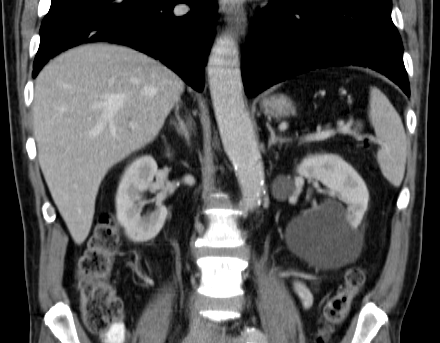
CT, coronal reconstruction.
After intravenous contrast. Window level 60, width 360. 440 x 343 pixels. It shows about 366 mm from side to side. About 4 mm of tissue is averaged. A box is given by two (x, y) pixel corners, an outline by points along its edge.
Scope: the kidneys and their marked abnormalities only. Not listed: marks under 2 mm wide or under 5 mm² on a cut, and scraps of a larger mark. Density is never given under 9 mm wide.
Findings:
Right kidney tissue: outline (145, 155) (150, 155) (154, 158) (157, 164) (157, 171) (152, 185) (142, 196) (140, 206) (143, 212) (140, 214) (144, 217) (149, 217) (156, 206) (163, 205) (167, 208) (167, 216) (163, 226) (156, 236) (152, 240) (147, 242) (140, 242) (130, 239) (120, 225) (116, 210) (116, 200) (120, 178) (130, 164) (134, 162) (138, 157). Left kidney tissue: outline (318, 153) (327, 153) (340, 156) (346, 162) (351, 164) (356, 172) (362, 178) (368, 190) (368, 203) (366, 211) (358, 228) (354, 227) (346, 218) (346, 212) (344, 211) (345, 203) (343, 201) (343, 196) (341, 193) (331, 190) (317, 178) (309, 175) (297, 174) (296, 170) (298, 166) (305, 158).
- Focal abnormality of the left kidney, medial part, 2.4 x 2.0 cm, at (269, 174)-(297, 203); separate from the kidney tissue on this cut, joined to it elsewhere; attenuation near 15 HU, near water density.
- 6.6 x 6.0 cm focal abnormality of the left kidney, outline (328, 198) (337, 200) (341, 203) (341, 205) (344, 206) (347, 219) (355, 227) (364, 231) (364, 240) (362, 252) (359, 258) (351, 264) (338, 269) (323, 271) (314, 269) (293, 254) (285, 243) (285, 236) (289, 222) (293, 218) (298, 216) (305, 210) (313, 209) (315, 205) (325, 201); mean about 5 HU, near water density.